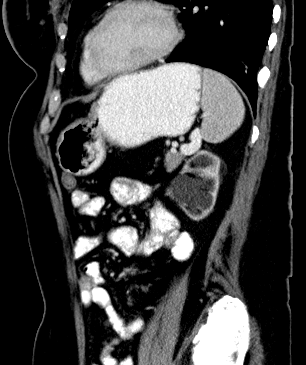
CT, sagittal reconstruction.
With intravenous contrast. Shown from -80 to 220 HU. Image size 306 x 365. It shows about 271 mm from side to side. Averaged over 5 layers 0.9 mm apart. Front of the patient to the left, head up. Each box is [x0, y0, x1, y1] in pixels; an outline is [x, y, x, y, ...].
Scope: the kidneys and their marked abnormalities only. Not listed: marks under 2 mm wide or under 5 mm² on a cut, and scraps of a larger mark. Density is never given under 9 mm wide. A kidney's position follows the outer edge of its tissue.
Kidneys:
Left kidney [181, 149, 222, 223].
No focal abnormality is marked in the left kidney on this image.